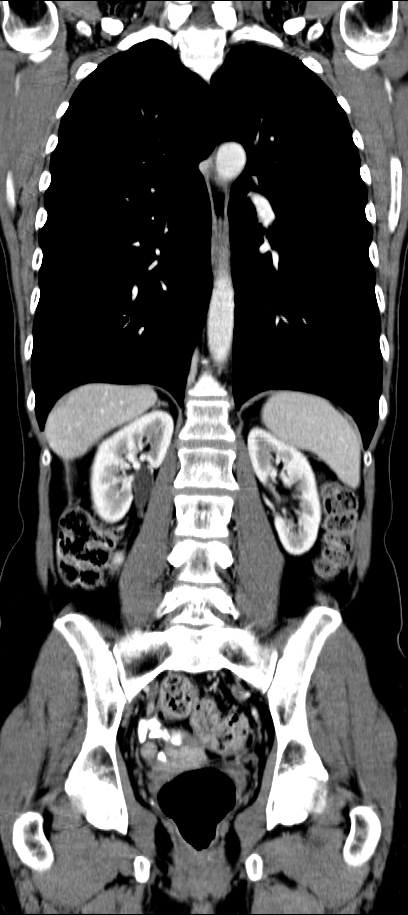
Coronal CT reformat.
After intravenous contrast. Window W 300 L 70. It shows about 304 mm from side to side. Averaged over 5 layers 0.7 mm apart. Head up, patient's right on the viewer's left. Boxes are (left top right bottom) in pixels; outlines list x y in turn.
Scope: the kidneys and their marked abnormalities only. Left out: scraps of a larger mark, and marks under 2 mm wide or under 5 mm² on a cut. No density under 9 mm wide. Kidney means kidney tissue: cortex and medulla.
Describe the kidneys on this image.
Right kidney tissue: outline (155 410 167 412 174 421 172 438 170 441 170 445 166 451 164 461 157 468 152 468 145 461 145 455 150 448 148 445 145 445 139 453 126 457 128 459 124 462 125 467 121 474 123 476 128 476 133 483 133 499 125 516 119 522 113 525 107 523 95 511 92 498 91 479 96 453 102 442 112 434 135 419 142 417). Left kidney tissue: outline (252 429 267 430 287 445 294 449 297 449 306 457 313 470 317 484 318 496 320 500 321 519 318 527 317 538 313 546 305 554 301 554 298 556 290 554 283 546 275 526 275 516 280 515 288 518 288 522 293 527 302 527 300 521 301 514 298 493 291 484 288 484 286 482 287 471 283 469 283 463 278 458 275 459 272 462 273 472 268 483 263 484 260 482 256 476 254 467 252 465 248 449 248 436).
No focal abnormality is recorded in either kidney on this cut.